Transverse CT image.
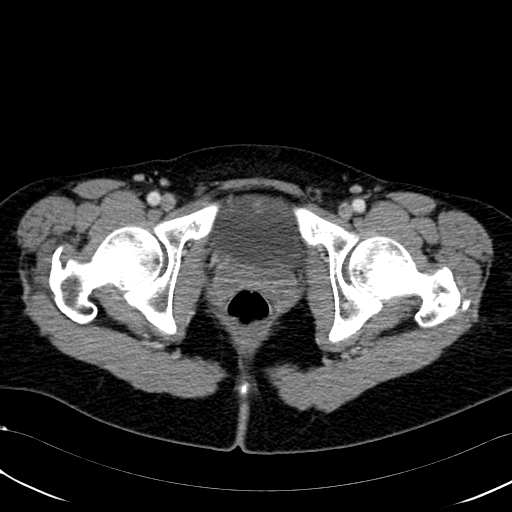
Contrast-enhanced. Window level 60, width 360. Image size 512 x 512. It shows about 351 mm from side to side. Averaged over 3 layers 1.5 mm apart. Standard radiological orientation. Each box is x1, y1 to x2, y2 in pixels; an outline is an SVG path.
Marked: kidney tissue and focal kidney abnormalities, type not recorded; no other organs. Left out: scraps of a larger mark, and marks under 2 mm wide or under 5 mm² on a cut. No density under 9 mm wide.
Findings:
This slice is roughly 18 cm below the level of the kidneys and shows no kidney.